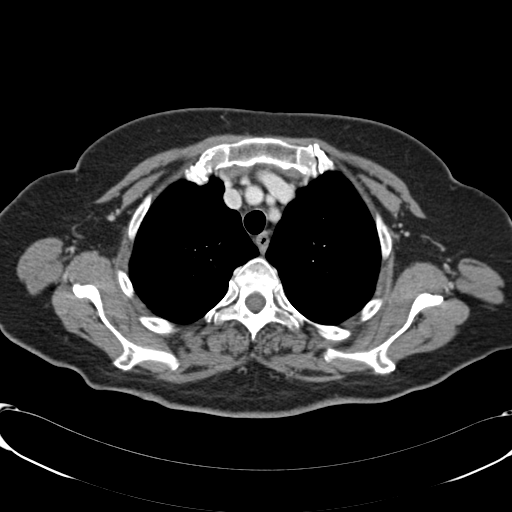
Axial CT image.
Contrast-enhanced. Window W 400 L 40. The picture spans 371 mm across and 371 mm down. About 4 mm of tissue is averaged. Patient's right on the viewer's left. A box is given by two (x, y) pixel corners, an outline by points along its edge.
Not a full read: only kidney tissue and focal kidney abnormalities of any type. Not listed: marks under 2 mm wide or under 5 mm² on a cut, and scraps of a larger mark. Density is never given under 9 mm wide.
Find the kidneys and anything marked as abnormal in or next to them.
This slice is roughly 19 cm above the level of the kidneys and shows no kidney.